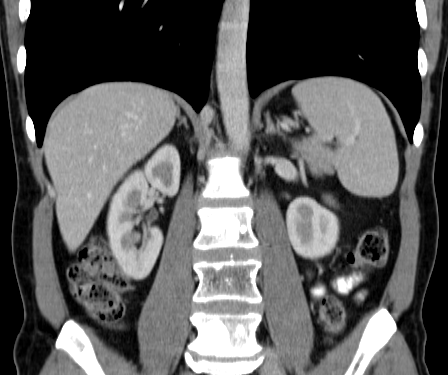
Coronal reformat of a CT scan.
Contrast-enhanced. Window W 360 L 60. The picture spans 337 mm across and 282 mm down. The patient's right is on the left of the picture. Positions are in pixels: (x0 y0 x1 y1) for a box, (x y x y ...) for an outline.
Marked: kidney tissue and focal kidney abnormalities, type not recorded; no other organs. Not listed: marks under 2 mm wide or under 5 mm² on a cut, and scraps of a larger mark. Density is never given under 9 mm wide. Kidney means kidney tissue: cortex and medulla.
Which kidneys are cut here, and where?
The right renal parenchyma is at (105 142 183 282). Left kidney (285 195 342 260).
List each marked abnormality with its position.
No focal abnormality is marked in either kidney on this image.